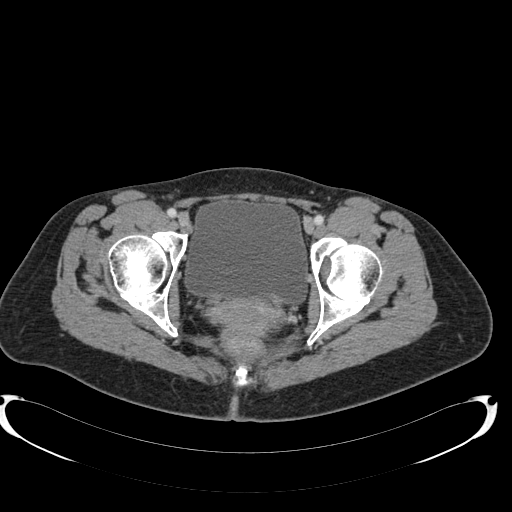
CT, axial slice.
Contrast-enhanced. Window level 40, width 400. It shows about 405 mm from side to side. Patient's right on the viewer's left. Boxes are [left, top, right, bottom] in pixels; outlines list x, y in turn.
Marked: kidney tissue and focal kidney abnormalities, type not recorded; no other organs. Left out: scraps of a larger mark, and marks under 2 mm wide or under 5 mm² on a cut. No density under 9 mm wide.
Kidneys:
No kidney is on this slice, which lies roughly 17 cm below the level of the kidney.